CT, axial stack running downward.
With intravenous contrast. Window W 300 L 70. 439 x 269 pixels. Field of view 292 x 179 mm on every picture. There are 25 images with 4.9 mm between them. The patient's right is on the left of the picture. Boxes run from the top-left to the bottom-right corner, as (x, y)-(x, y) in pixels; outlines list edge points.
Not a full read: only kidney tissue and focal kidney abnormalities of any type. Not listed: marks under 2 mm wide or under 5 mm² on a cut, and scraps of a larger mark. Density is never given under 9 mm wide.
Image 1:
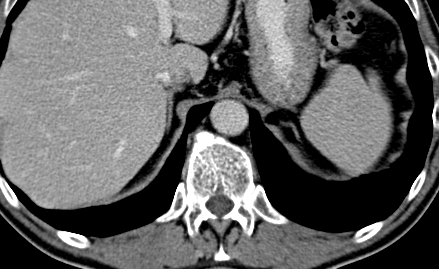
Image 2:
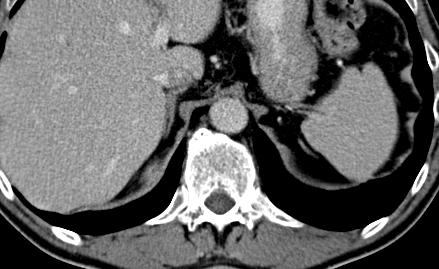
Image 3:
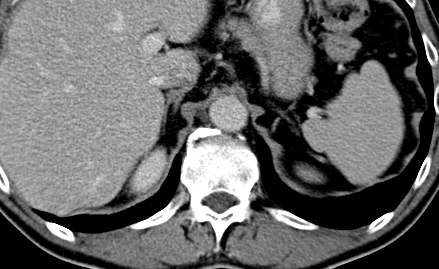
Left kidney: first seen on image 3. The right kidney comes into view on image 3. No focal abnormality is marked on images 1 to 3.
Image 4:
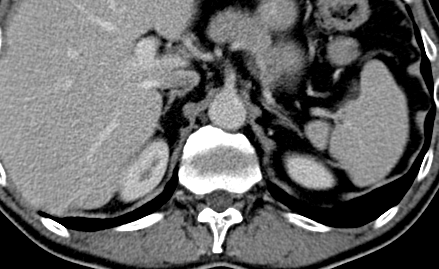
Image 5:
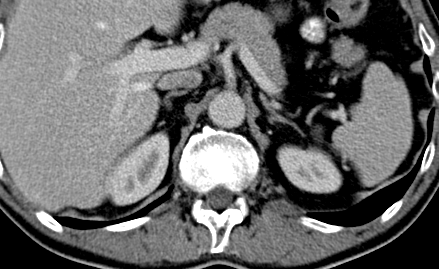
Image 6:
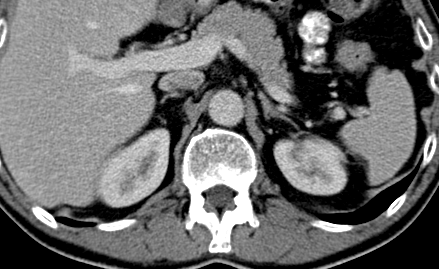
On image 4, right kidney (118, 139)-(170, 203) and left kidney (284, 154)-(336, 191).
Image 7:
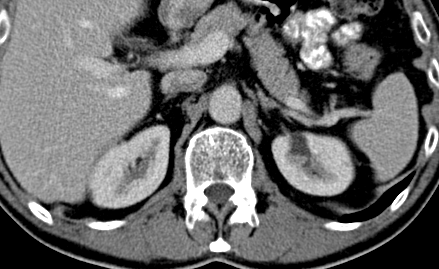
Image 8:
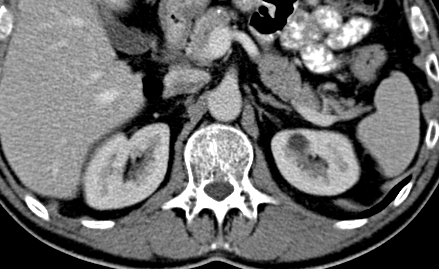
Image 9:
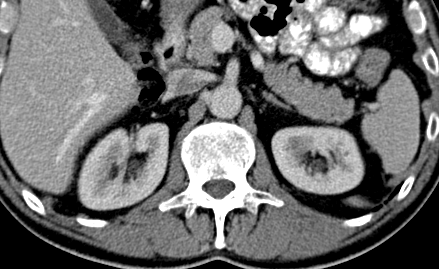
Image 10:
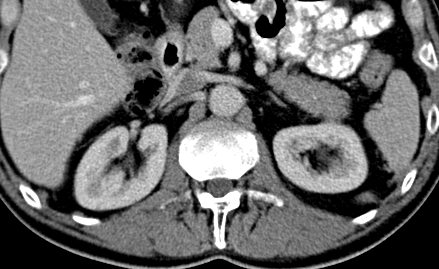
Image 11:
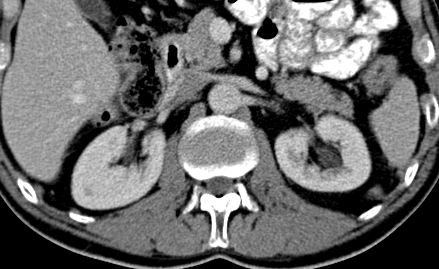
On image 9, right kidney (76, 121)-(171, 213) and left kidney (269, 125)-(366, 197). 16 x 13 mm focal abnormality of the left kidney, anteromedial upper pole, on images 7 to 8, widest on image 7 at outline (298, 133) (303, 134) (306, 137) (306, 143) (309, 147) (309, 152) (307, 155) (296, 155) (293, 154) (291, 151) (290, 137) (292, 135); attenuation near 5 HU, close to water in density.
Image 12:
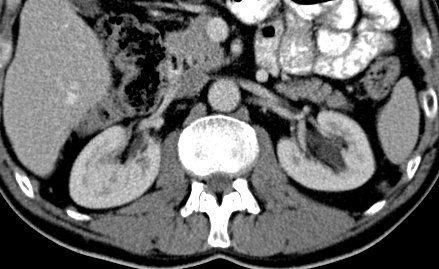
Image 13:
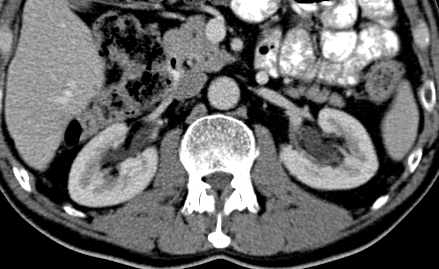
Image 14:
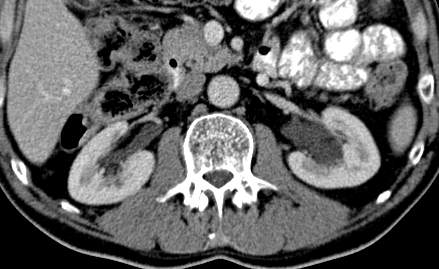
On image 12, right kidney (68, 124)-(162, 210) and left kidney (276, 110)-(376, 193).
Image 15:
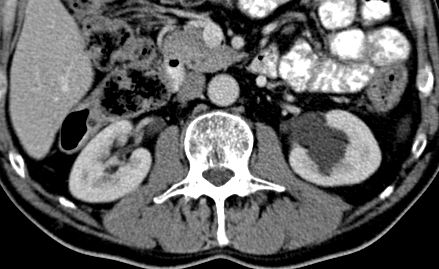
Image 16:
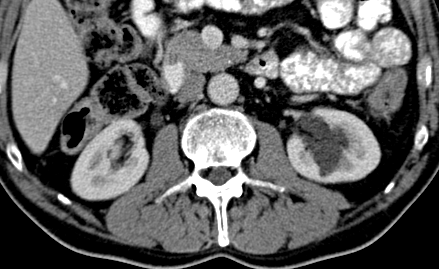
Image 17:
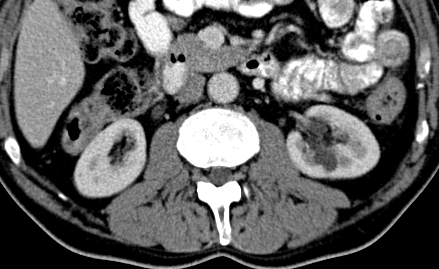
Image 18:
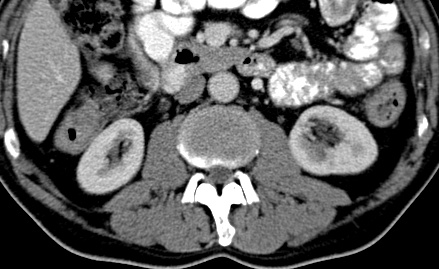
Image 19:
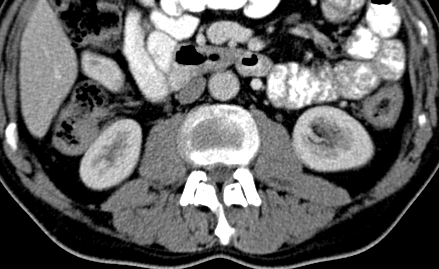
Image 19: right kidney (79, 118)-(143, 191) and left kidney (292, 104)-(375, 173).
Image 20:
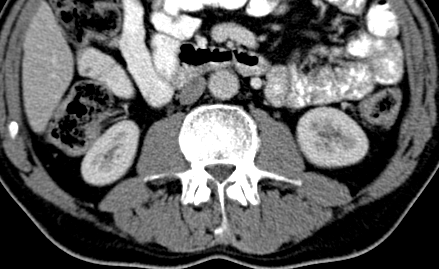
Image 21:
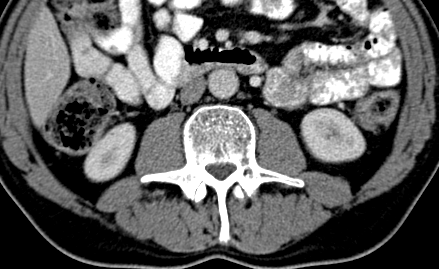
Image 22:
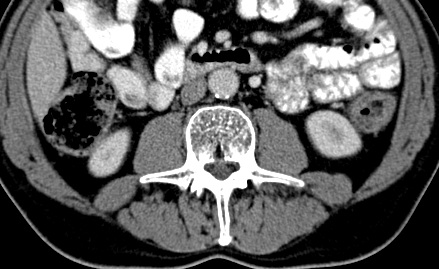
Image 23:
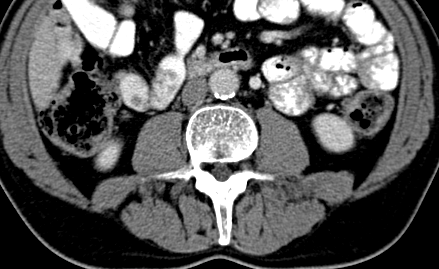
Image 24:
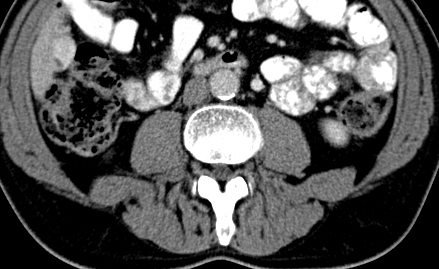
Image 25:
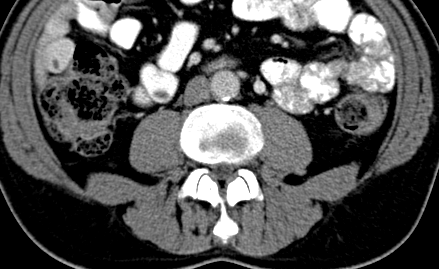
On image 20, right kidney (80, 118)-(141, 186) and left kidney (295, 104)-(371, 170). Images 20 to 25: no focal abnormality recorded. The right kidney ends on image 23. Left kidney: last seen on image 24.
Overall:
Right kidney: about 11 cm long, about 150 mL of kidney tissue, no marked focal abnormalities.
The left kidney measures about 11.5 cm from pole to pole (tissue volume about 160 mL), with one marked focal abnormality seen on these images.